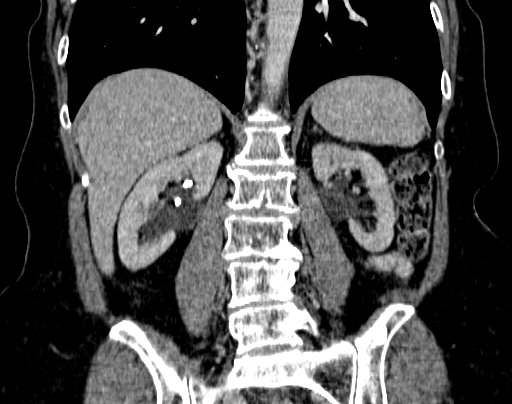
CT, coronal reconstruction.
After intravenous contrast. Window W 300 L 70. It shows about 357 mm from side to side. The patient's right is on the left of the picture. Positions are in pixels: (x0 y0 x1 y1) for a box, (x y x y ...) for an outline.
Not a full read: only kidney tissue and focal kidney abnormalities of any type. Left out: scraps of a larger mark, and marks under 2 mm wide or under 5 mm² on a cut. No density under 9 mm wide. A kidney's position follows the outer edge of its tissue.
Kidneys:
Right kidney tissue: (116 140 224 271). Left kidney tissue: (311 142 397 256).
No focal abnormality is marked in either kidney on this image.